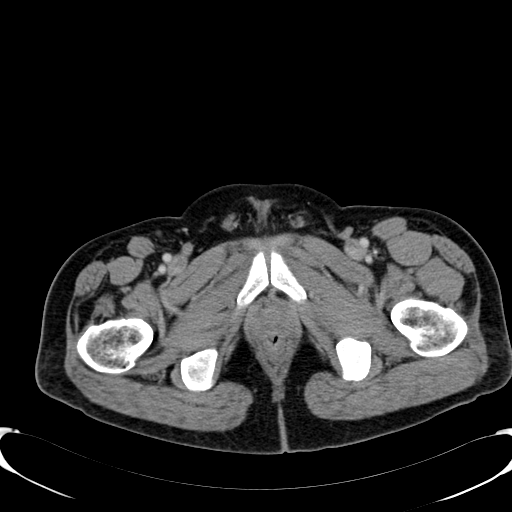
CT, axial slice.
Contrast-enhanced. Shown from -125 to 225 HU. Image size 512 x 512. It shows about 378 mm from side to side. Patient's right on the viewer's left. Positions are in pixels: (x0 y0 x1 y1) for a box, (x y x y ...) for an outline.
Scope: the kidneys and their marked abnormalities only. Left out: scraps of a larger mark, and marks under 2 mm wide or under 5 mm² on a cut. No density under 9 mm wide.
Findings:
This slice is roughly 18 cm below the level of the kidney and shows no kidney.